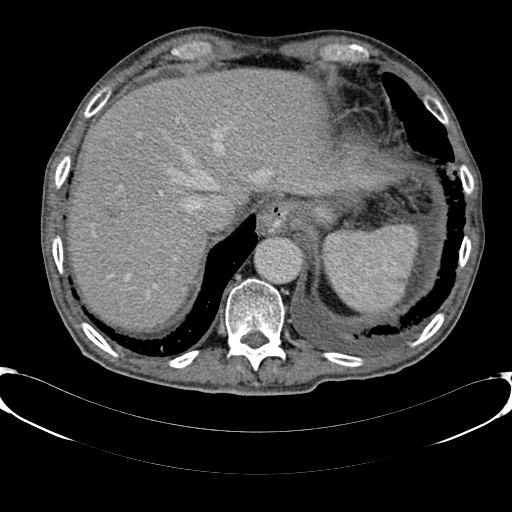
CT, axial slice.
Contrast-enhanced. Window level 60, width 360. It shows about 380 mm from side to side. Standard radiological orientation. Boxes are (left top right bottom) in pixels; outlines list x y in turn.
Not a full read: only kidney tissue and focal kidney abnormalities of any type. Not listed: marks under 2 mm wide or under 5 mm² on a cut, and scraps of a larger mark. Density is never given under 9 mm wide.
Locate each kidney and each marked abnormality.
No kidney is on this slice, which lies less than 3 cm above the level of the kidneys.